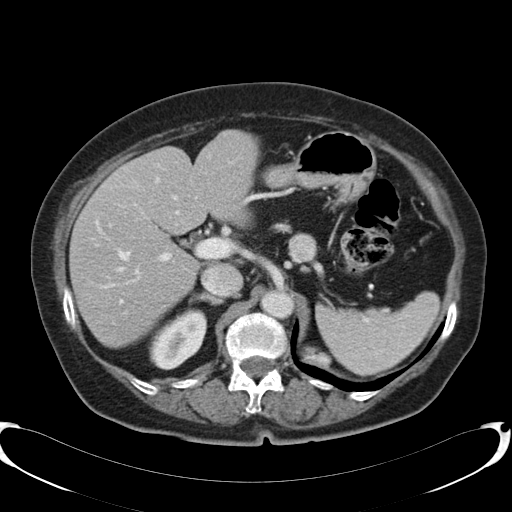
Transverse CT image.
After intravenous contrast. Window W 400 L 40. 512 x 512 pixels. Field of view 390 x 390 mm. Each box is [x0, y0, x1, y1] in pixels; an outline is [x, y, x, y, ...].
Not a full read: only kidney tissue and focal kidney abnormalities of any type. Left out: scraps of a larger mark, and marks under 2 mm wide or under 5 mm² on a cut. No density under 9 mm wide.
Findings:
Right kidney tissue: [149, 310, 208, 372]; the slice crosses its upper third. The left kidney is not seen on this cut.
No focal lesion is recorded in the right kidney on this cut.